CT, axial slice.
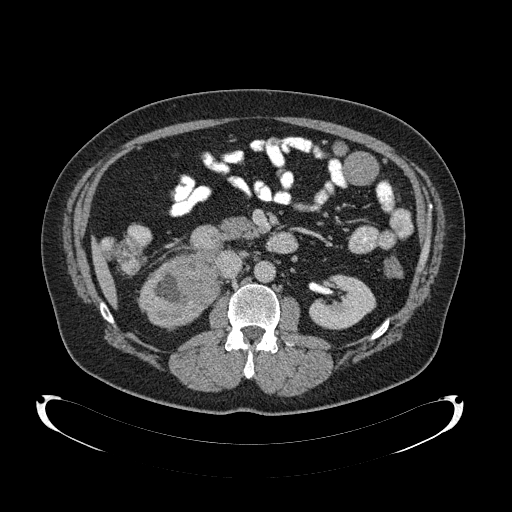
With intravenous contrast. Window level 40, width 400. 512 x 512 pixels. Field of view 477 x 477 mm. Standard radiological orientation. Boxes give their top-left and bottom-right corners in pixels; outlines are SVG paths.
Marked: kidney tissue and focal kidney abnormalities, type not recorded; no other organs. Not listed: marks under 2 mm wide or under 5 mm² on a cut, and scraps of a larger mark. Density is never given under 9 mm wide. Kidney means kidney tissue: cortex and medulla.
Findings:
Right kidney tissue: outline M178 254H185V260L183 261L179 269L180 279L178 282V287L174 285L173 280L170 277H167L159 285L157 289L158 293L166 298L173 300L179 305H181L185 301L181 292L188 294L194 302L201 304H211L205 308L193 321L185 324L184 326L176 329H162L153 324L149 320L143 309L140 308V290L143 289L149 278L154 273Z, cut through its interpolar region. Left kidney tissue: outline M335 275L353 276L362 281L367 285L372 292L375 300L373 309L370 313L363 319L346 329L327 328L314 322L310 316V307L316 302H321L330 306H334L343 301L345 292L339 289L337 285L330 280L331 276Z; the slice crosses its interpolar region.
The right kidney has a lesion of 50 mm, anteromedial part, outline M185 255H192L199 259H203L208 264L209 268L216 271L215 273L219 277L214 279L219 281L217 291L219 295L213 302L208 304L196 303L193 302L187 294L179 291L178 281L181 280H179V268L183 260L187 259L184 258Z; average density 65 HU, close to the kidney tissue beside it (about 65 HU).
No lesion is recorded in the left kidney on this cut.